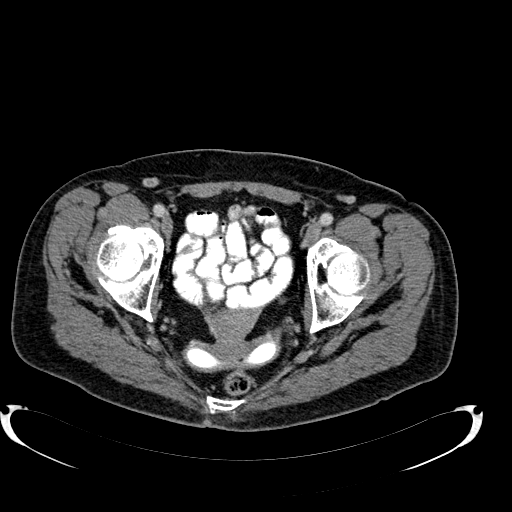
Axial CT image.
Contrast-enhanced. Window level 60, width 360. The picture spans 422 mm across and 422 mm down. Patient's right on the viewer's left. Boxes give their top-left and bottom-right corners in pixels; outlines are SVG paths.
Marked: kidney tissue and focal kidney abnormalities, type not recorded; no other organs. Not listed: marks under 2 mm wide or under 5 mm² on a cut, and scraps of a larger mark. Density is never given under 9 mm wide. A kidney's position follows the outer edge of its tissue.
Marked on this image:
The slice lies below the level of the kidneys, by about 16 cm; no kidney tissue is cut.